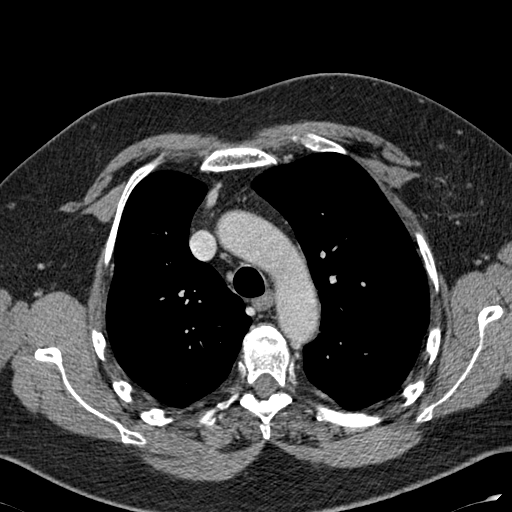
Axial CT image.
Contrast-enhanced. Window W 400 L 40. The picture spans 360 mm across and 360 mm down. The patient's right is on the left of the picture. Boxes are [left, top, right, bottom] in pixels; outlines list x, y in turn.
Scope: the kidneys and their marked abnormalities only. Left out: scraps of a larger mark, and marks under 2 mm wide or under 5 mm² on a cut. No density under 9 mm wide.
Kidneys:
This slice is about 20 cm above the level of the kidneys and shows no kidney.